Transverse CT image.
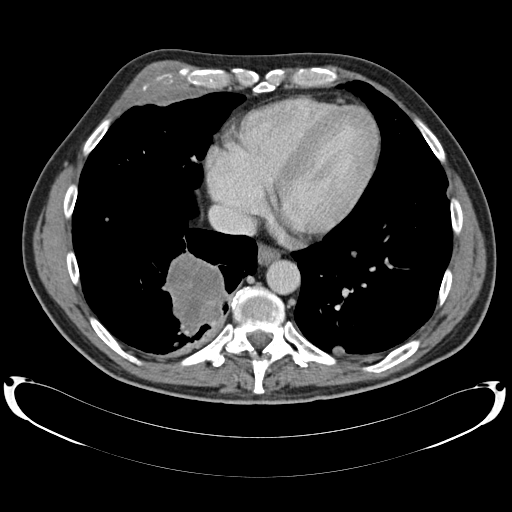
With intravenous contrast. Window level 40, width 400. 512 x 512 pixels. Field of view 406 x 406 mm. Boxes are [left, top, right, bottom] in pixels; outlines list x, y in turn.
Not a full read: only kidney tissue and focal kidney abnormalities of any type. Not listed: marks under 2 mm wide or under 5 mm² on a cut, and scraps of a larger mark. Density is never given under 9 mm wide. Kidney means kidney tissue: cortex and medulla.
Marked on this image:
This slice is about 8 cm above the level of the kidneys and shows no kidney.